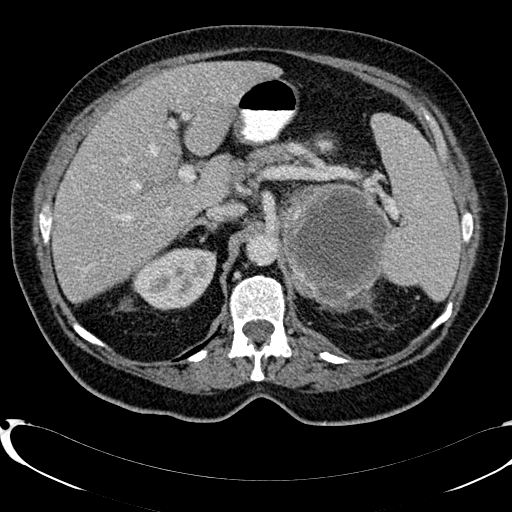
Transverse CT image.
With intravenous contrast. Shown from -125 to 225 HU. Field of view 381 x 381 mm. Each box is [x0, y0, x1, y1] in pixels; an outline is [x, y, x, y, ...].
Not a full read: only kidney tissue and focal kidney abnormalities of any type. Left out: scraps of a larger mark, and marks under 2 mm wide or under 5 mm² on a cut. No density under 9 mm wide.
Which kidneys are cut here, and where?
The right renal parenchyma is at [132, 247, 218, 311], cut through its upper pole. No left kidney tissue is outlined on this cut, only the mass.
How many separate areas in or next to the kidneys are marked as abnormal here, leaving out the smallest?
Two.
The right kidney has a lesion of 12 by 10 mm, posterolateral part, at [118, 297, 133, 312]; on this cut it lies apart from the kidney tissue, which it reaches on other slices; about 15 HU inside, close to water in density.
Mass next to the left kidney, 92 by 79 mm, outline [325, 184, 345, 185, 370, 198, 380, 210, 388, 223, 388, 235, 380, 261, 380, 270, 375, 282, 369, 289, 366, 289, 355, 296, 344, 306, 331, 306, 318, 303, 313, 297, 308, 287, 295, 274, 290, 265, 288, 256, 284, 248, 284, 232, 291, 206, 298, 196, 307, 189]; more likely adrenal than renal; mean about 30 HU.